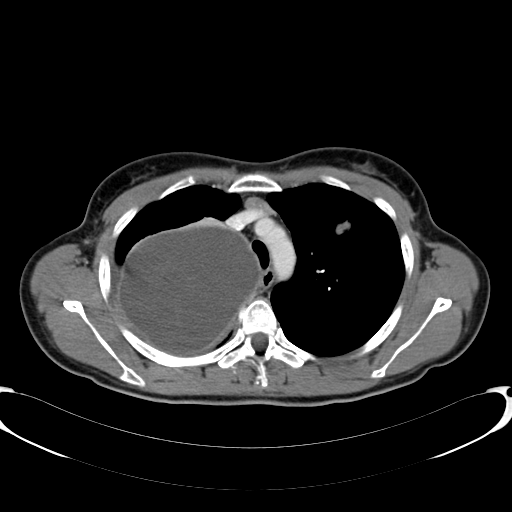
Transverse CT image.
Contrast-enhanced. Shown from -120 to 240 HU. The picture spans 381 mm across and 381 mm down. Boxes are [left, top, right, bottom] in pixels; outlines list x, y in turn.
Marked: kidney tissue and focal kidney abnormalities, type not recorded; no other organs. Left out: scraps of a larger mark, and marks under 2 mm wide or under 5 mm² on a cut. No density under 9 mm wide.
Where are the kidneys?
No kidney is on this slice, which lies roughly 18 cm above the level of the kidneys.
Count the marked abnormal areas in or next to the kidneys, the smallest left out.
None.